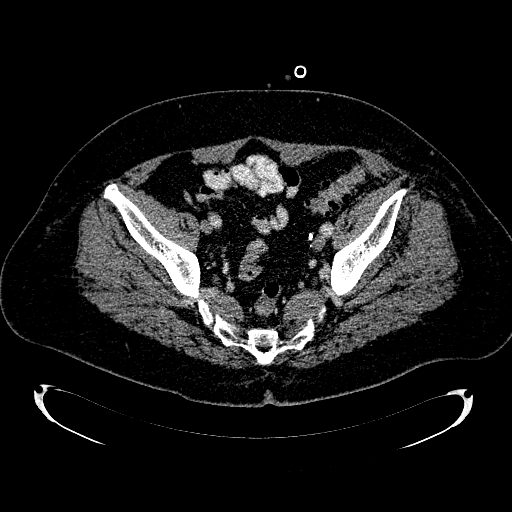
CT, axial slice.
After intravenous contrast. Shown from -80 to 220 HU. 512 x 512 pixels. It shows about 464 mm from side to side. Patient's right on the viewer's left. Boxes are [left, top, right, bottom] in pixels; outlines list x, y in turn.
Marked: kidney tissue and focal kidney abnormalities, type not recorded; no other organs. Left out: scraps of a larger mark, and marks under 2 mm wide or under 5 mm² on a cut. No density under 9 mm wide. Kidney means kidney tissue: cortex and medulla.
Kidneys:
The slice lies below the level of the kidneys, by roughly 13 cm; no kidney tissue is cut.